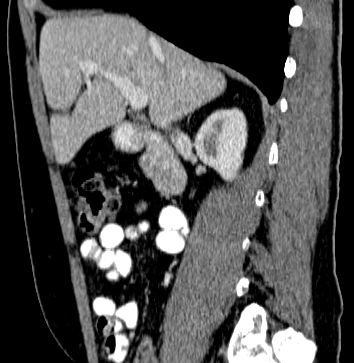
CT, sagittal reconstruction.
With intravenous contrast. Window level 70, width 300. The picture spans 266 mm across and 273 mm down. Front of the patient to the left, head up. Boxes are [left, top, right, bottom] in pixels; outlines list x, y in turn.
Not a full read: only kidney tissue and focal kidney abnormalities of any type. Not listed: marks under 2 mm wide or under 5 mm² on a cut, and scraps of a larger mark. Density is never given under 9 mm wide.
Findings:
Right kidney tissue: outline [233, 108, 240, 110, 246, 120, 248, 130, 248, 142, 242, 155, 242, 170, 240, 175, 234, 180, 225, 180, 222, 178, 220, 174, 209, 166, 205, 165, 200, 160, 195, 148, 195, 138, 202, 124, 211, 114, 218, 110, 231, 110].
No focal abnormality is marked in the right kidney on this image.